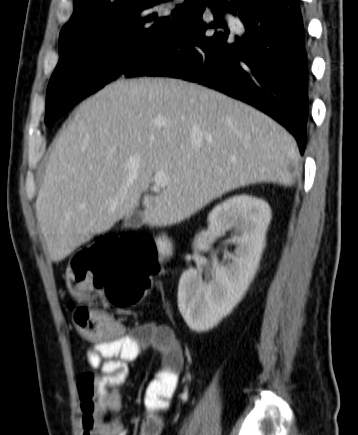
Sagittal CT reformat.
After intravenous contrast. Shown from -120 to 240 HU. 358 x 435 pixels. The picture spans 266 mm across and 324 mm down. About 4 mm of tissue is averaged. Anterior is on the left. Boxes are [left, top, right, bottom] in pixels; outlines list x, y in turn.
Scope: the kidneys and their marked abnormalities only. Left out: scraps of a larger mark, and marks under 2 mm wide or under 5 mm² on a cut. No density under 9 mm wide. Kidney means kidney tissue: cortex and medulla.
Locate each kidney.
The right renal parenchyma is at [175, 191, 272, 335].
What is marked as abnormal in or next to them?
No abnormality is recorded in the right kidney on this cut.